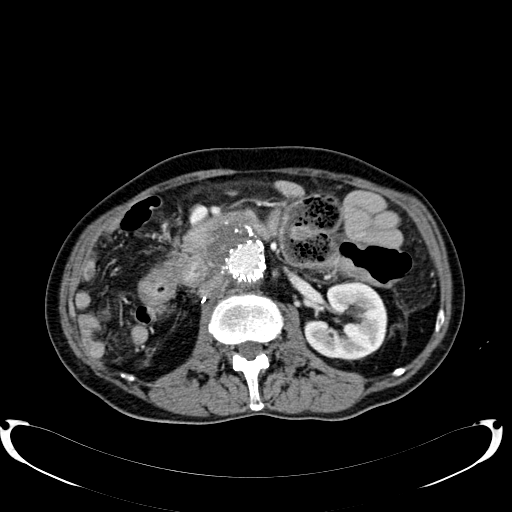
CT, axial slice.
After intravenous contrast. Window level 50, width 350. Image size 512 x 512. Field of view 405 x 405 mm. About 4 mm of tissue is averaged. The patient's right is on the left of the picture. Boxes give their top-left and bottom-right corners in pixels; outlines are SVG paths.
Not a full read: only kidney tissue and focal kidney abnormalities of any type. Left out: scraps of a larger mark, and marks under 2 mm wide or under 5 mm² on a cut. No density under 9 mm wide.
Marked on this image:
The right renal fossa holds no kidney. Left kidney tissue: outline M348 283L367 284L368 286L372 287L381 297L387 312L386 336L384 337L383 344L379 347V349L362 359H343L326 357L325 355L319 353L318 351L312 348L308 343L305 327L307 322L322 321L325 322L331 329L338 331V333L342 336L344 334V326L346 324H358L362 320L361 319L363 314L368 309L366 308L356 304L350 305L346 309L337 311L334 309L329 299L327 298V291L331 287L338 286L339 284Z, cut through its middle third.
| Finding and side | Description | Size on this cut | Attenuation | Position |
|---|---|---|---|---|
| focal lesion, left kidney | anterior part | 16 by 11 mm | attenuation near 15 HU, hypodense to the adjacent parenchyma (130 HU) | x1=346 y1=303 x2=369 y2=319 |